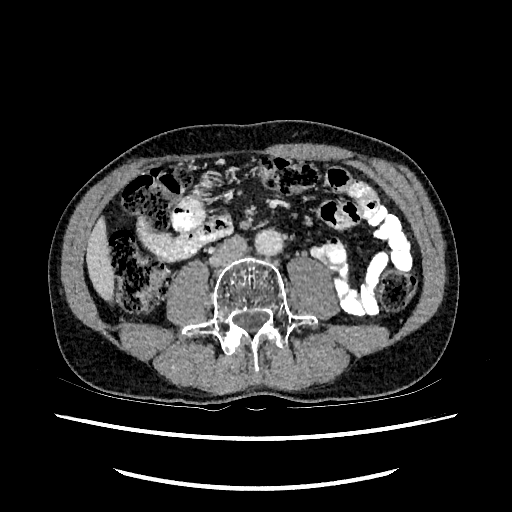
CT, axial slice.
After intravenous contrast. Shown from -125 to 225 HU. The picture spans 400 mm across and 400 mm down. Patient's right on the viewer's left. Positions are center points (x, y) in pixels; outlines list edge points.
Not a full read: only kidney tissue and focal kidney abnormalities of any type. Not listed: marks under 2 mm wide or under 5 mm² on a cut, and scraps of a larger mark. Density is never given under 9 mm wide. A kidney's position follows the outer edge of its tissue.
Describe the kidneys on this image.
The slice lies below the level of the kidneys, by less than 3 cm; no kidney tissue is cut.